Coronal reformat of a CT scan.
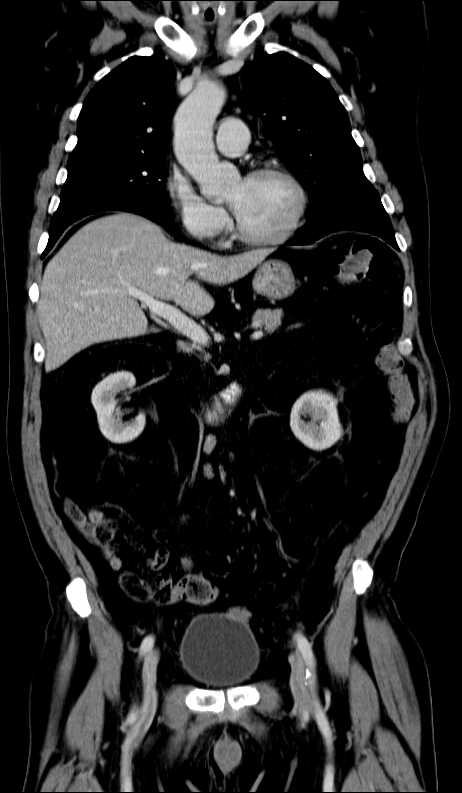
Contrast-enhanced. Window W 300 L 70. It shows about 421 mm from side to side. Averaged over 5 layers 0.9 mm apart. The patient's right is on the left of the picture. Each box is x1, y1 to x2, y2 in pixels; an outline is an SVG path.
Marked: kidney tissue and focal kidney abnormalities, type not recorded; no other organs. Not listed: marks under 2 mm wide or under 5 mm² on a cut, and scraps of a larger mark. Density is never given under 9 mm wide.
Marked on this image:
The right renal parenchyma is at x1=89 y1=368 x2=148 y2=445. Left kidney tissue: x1=288 y1=387 x2=345 y2=453.
No lesion is recorded in either kidney on this cut.